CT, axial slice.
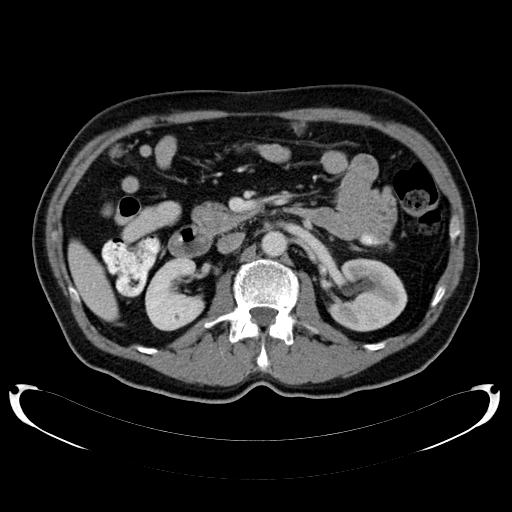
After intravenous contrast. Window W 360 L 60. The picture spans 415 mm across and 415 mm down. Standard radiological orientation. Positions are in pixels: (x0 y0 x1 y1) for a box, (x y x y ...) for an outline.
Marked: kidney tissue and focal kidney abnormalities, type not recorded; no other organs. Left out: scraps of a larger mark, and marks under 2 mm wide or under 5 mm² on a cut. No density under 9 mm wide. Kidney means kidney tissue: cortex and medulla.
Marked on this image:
Right kidney tissue: (143 256 205 333), at the level of its mid portion. Left kidney tissue: (326 257 410 334); the slice crosses its mid portion.
Lesion of the right kidney, at (173 314 180 321); under 5 mm on this cut.
No lesion is recorded in the left kidney on this cut.